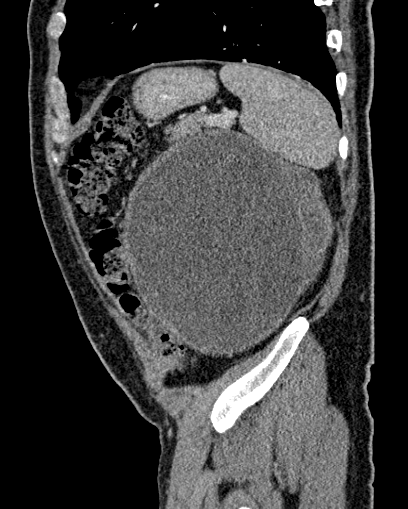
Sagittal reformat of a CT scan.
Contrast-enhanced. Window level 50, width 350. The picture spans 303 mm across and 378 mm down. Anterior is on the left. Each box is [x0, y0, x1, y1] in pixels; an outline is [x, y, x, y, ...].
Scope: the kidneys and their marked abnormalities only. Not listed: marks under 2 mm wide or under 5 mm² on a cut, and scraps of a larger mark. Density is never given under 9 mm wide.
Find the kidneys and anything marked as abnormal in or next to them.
Left kidney tissue: outline [280, 159, 295, 167, 308, 171, 315, 177, 325, 194, 332, 217, 329, 244, 310, 276, 302, 250, 302, 238, 297, 229, 294, 207, 288, 187, 283, 176].
- The left kidney has an abnormality of 166 mm, outline [210, 130, 222, 130, 248, 137, 255, 144, 272, 152, 280, 159, 282, 171, 290, 191, 295, 209, 297, 227, 302, 237, 302, 248, 309, 270, 309, 281, 304, 292, 283, 323, 277, 327, 278, 329, 261, 343, 254, 345, 246, 350, 231, 353, 212, 353, 197, 350, 188, 346, 170, 331, 169, 328, 156, 317, 140, 298, 132, 278, 130, 261, 123, 250, 123, 224, 125, 211, 131, 193, 140, 178, 173, 145, 186, 140, 196, 134]; average density 10 HU.